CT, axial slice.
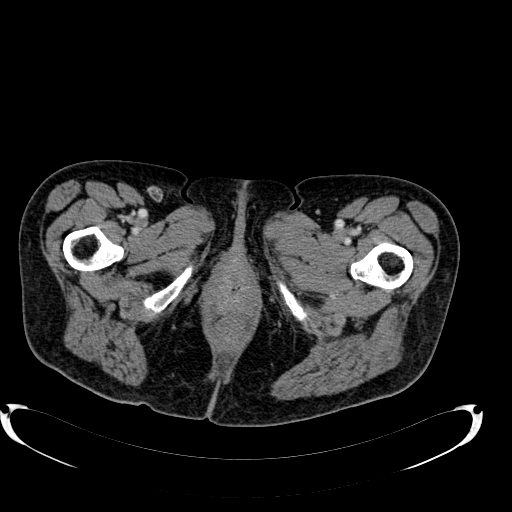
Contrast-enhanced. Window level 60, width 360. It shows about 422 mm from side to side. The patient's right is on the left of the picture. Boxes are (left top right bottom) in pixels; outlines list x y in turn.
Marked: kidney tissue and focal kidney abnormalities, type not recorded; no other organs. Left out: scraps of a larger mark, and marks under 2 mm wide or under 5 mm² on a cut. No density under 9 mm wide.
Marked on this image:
This slice is about 24 cm below the level of the kidneys and shows no kidney.